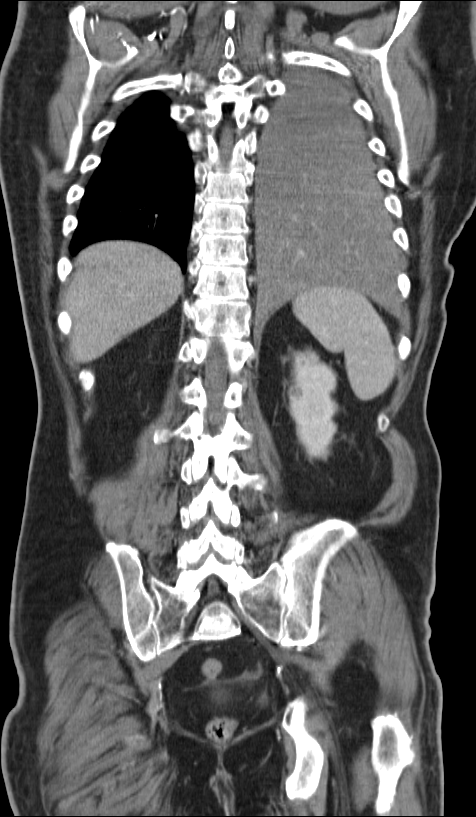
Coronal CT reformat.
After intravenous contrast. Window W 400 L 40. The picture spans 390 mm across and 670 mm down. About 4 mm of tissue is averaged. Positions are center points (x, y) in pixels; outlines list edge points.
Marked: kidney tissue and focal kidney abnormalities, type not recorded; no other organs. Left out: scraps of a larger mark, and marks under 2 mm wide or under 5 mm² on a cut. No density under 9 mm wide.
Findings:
No right kidney on this image. Left kidney tissue: outline (306, 352) (314, 353) (320, 362) (329, 367) (336, 376) (336, 388) (332, 395) (332, 398) (337, 408) (333, 418) (336, 425) (336, 432) (331, 445) (328, 449) (328, 453) (325, 456) (317, 457) (310, 456) (301, 442) (298, 436) (296, 422) (291, 413) (290, 404) (291, 397) (299, 398) (303, 395) (298, 387) (290, 390) (289, 389) (290, 384) (295, 382) (294, 359) (297, 354) (304, 354).
Focal abnormality of the left kidney, medial part, 13 x 10 mm, at center (296, 393); about 55 HU inside, hypodense to the adjacent parenchyma (130 HU).